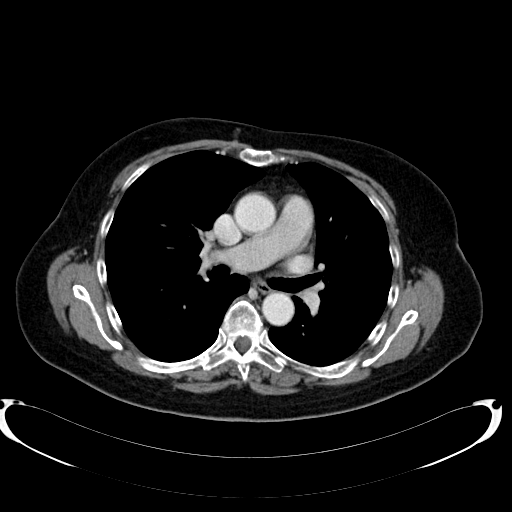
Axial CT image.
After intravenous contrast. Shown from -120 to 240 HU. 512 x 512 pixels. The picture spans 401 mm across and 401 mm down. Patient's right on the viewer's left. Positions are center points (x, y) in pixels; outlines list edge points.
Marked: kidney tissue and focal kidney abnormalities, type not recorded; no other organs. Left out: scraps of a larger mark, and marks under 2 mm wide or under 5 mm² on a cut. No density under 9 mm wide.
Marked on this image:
This slice is roughly 14 cm above the level of the kidneys and shows no kidney.